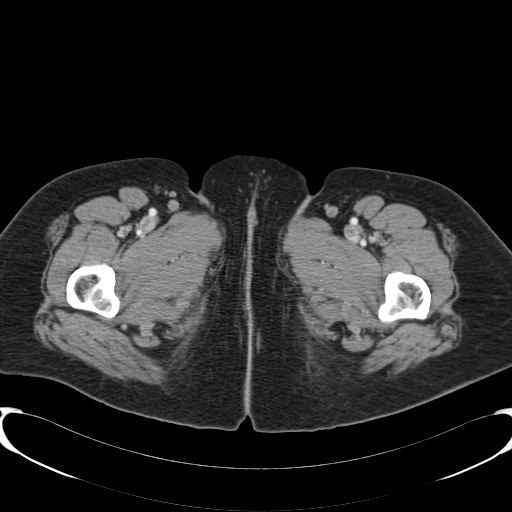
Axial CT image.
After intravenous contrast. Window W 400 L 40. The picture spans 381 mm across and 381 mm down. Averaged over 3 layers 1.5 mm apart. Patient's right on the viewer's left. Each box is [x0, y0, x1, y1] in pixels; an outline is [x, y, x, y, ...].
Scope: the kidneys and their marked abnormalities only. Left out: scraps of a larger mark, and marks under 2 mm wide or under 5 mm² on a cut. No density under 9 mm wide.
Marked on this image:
This slice is roughly 23 cm below the level of the kidneys and shows no kidney.